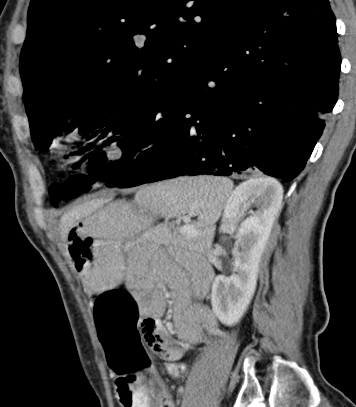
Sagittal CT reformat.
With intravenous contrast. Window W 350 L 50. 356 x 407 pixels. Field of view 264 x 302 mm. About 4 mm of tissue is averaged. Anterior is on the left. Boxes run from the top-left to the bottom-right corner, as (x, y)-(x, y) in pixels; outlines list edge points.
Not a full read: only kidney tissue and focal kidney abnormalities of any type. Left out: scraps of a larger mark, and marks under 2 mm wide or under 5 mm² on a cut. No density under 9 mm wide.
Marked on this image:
Left kidney tissue: outline (255, 178) (273, 178) (277, 180) (284, 191) (283, 202) (282, 207) (272, 228) (270, 240) (268, 242) (260, 264) (259, 276) (255, 293) (242, 318) (237, 323) (228, 326) (217, 320) (213, 314) (212, 286) (215, 278) (221, 273) (224, 273) (227, 276) (232, 275) (234, 273) (236, 238) (233, 227) (239, 222) (234, 221) (231, 223) (223, 223) (222, 219) (224, 215) (225, 205) (233, 191) (244, 181).
No focal abnormality is marked in the left kidney on this image.